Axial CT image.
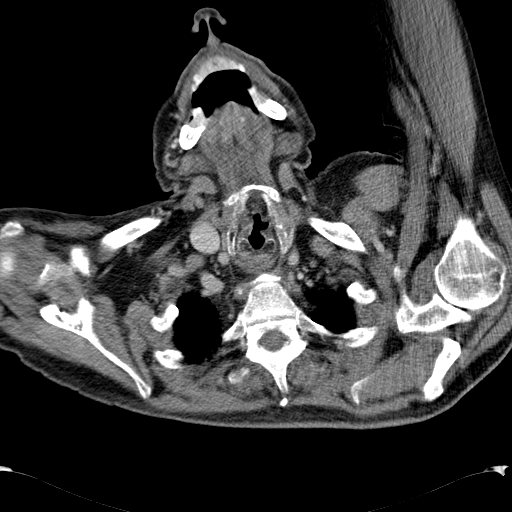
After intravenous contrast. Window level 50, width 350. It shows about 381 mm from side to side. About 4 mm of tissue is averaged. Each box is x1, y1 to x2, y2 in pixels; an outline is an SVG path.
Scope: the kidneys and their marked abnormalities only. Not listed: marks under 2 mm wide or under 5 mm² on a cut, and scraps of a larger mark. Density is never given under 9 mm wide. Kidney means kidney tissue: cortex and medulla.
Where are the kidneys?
This slice is about 25 cm above the level of the kidneys and shows no kidney.
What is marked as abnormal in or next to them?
None.